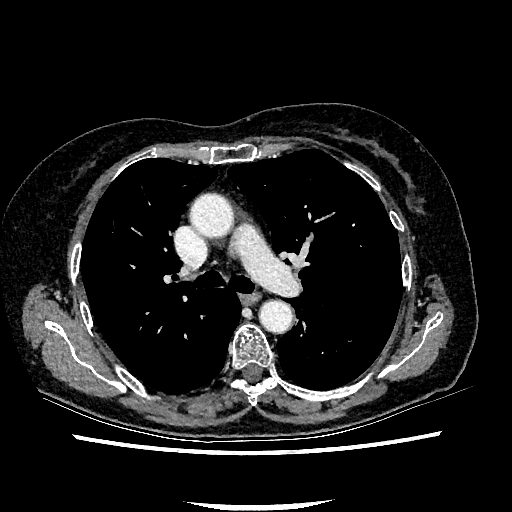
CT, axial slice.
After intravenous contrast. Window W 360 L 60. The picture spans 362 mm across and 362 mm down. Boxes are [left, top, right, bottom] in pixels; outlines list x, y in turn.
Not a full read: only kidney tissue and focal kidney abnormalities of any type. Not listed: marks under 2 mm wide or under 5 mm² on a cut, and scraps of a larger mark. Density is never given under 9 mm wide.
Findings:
This slice is about 17 cm above the level of the kidneys and shows no kidney.